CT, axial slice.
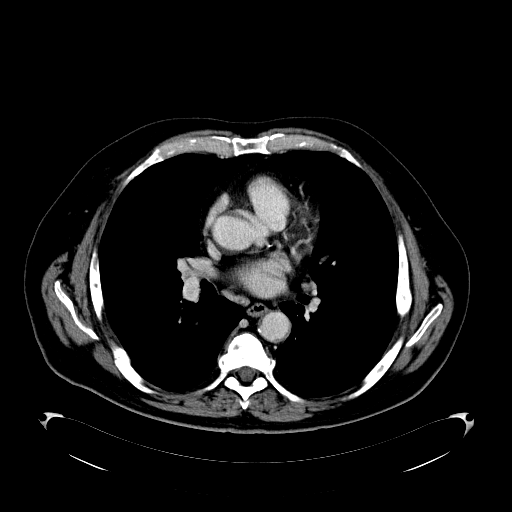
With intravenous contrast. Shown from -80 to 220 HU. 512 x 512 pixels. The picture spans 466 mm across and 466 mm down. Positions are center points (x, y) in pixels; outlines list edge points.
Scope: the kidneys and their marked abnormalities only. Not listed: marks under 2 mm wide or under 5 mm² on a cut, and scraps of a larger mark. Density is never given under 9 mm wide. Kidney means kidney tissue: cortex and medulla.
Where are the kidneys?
No kidney is on this slice, which lies roughly 17 cm above the level of the kidneys.
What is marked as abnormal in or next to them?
None.